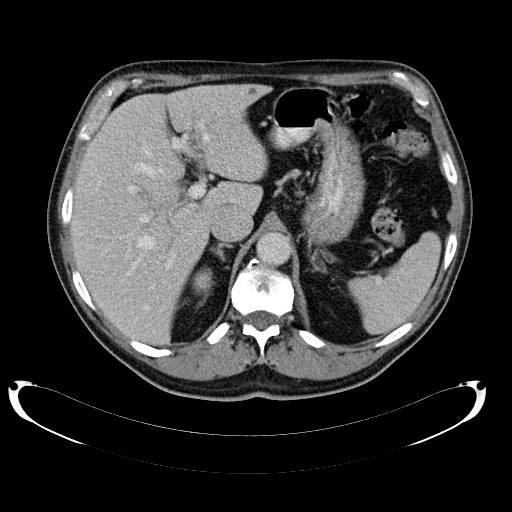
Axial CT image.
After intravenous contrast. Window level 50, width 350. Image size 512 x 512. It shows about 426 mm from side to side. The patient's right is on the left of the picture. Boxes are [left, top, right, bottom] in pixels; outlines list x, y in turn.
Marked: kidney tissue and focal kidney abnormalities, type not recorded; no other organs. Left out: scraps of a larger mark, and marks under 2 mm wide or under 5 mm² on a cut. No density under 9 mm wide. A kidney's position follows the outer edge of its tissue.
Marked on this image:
Right kidney tissue: outline [203, 271, 207, 271, 209, 273, 210, 281, 208, 286, 205, 289, 199, 290, 195, 287, 194, 281, 198, 274], cut through its upper pole. The left kidney is not seen on this cut.
The right kidney shows no marked focal lesion here.